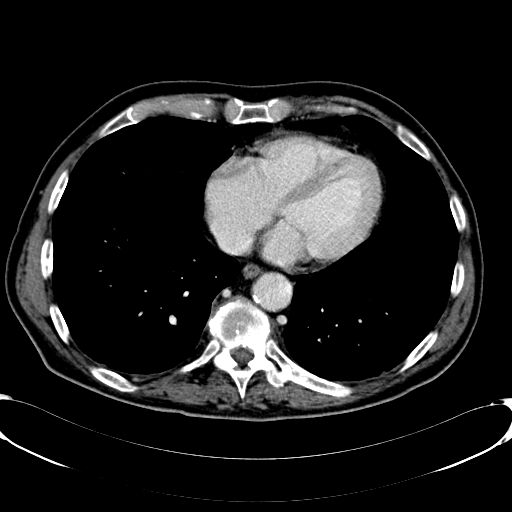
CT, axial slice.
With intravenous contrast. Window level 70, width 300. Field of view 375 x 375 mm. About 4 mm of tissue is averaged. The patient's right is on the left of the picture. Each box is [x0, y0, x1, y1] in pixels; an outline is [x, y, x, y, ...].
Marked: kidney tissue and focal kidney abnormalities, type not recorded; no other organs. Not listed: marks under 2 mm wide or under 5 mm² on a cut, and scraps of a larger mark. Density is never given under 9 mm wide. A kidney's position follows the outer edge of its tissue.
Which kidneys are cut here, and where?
This slice is roughly 9 cm above the level of the kidneys and shows no kidney.
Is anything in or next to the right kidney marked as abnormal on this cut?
No.
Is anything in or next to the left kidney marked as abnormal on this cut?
No.